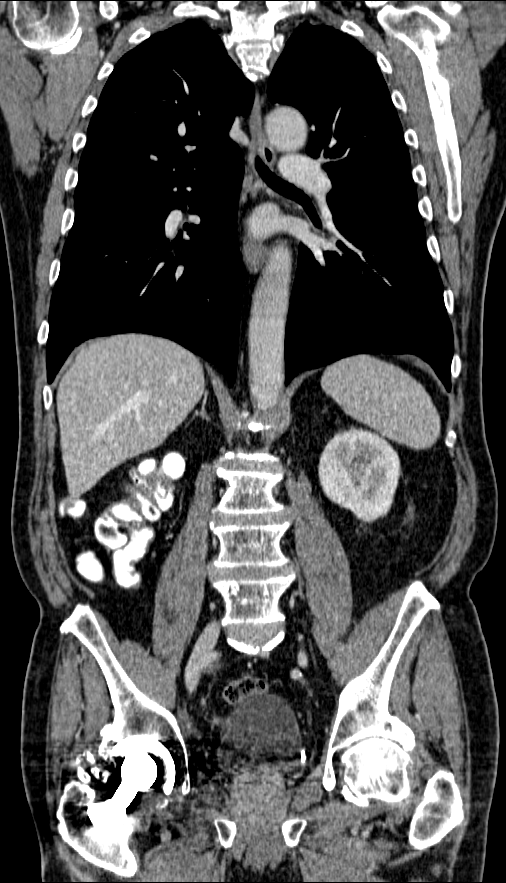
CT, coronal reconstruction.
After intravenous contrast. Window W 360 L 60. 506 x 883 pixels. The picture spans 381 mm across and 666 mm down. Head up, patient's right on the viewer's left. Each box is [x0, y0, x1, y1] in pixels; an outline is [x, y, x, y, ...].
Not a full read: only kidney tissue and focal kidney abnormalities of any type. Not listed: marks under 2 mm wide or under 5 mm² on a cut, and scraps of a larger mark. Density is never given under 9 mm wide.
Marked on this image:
No right kidney on this image. Left kidney tissue: outline [348, 428, 363, 428, 370, 432, 375, 432, 379, 436, 387, 440, 399, 456, 401, 474, 391, 509, 387, 515, 383, 515, 379, 519, 375, 519, 373, 521, 361, 521, 349, 509, 346, 507, 342, 507, 332, 501, 324, 493, 322, 485, 320, 483, 319, 466, 320, 458, 323, 455, 324, 448, 338, 432, 342, 432].
No focal lesion is recorded in the left kidney on this cut.